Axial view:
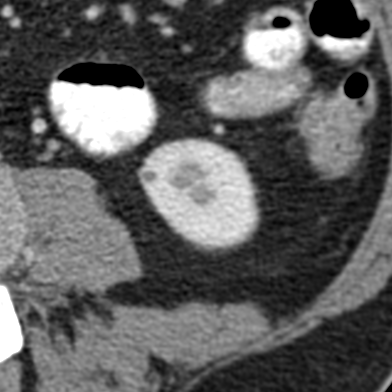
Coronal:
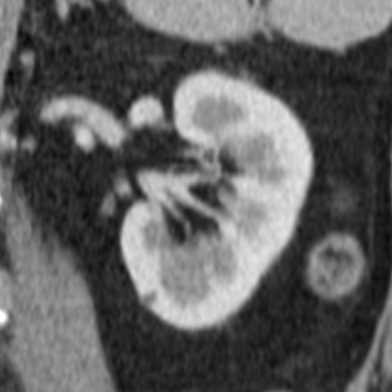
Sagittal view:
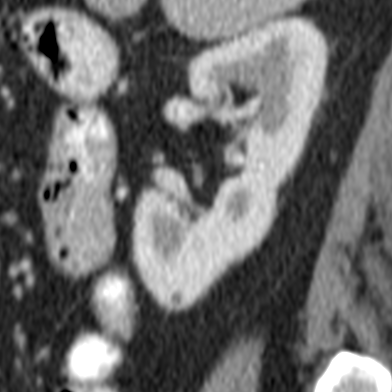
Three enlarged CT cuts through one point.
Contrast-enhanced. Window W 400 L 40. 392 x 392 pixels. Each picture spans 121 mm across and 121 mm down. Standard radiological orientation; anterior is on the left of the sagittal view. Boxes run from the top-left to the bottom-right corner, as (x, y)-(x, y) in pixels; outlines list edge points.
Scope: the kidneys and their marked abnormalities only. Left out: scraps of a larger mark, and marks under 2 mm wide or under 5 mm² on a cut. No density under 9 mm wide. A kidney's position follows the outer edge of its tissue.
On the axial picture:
Left kidney (138, 134)-(264, 253), at the level of its lower pole.
The left kidney has a focal abnormality of 5 by 4 mm, medial part, at (140, 168)-(159, 184).
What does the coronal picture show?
Left kidney tissue: (116, 67)-(315, 337).
7 by 5 mm focal abnormality of the left kidney, medial lower pole, at (137, 287)-(159, 308).
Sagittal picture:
Left kidney (130, 17)-(331, 312).
Left renal focal abnormality, at (169, 288)-(184, 307); smaller than 5 mm in this plane.
Axial (140, 168)-(159, 184), coronal (137, 287)-(159, 308) and sagittal (169, 288)-(184, 307) show the same focal abnormality: left kidney, medial lower pole, 6 mm wide, 4 mm deep and 5 mm tall on these cuts.